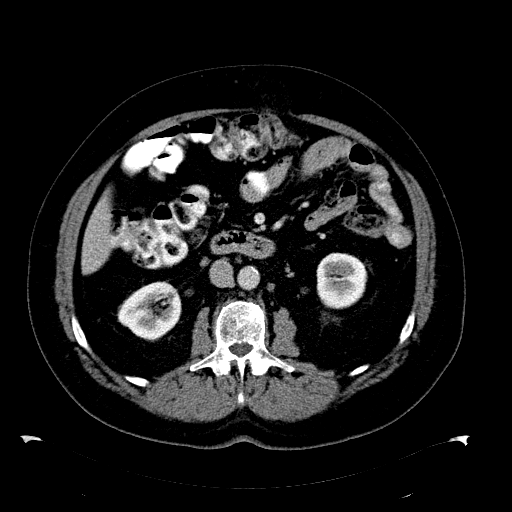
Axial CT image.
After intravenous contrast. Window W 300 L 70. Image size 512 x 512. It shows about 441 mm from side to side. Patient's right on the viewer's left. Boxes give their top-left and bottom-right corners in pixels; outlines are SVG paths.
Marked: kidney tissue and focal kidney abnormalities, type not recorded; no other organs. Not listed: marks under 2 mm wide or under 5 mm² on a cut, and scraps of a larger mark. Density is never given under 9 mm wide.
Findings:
Right kidney tissue: x1=116 y1=280 x2=183 y2=342. Left kidney x1=315 y1=251 x2=369 y2=310; the slice crosses its lower pole.
No focal abnormality is marked in either kidney on this image.